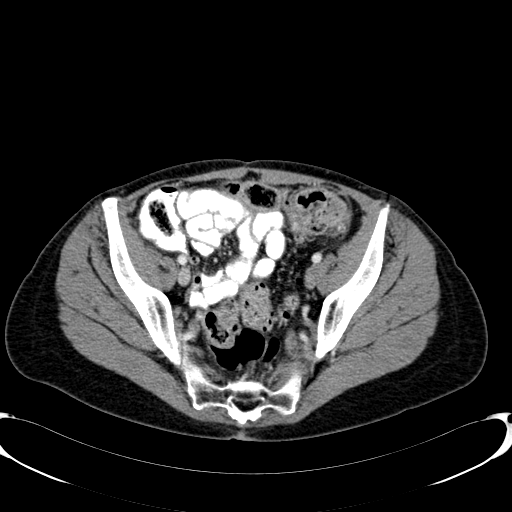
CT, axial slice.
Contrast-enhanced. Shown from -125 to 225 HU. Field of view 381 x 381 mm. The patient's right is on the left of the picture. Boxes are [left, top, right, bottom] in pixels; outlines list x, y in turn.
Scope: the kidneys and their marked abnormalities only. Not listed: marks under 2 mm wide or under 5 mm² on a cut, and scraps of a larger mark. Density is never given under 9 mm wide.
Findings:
This slice is roughly 12 cm below the level of the kidneys and shows no kidney.